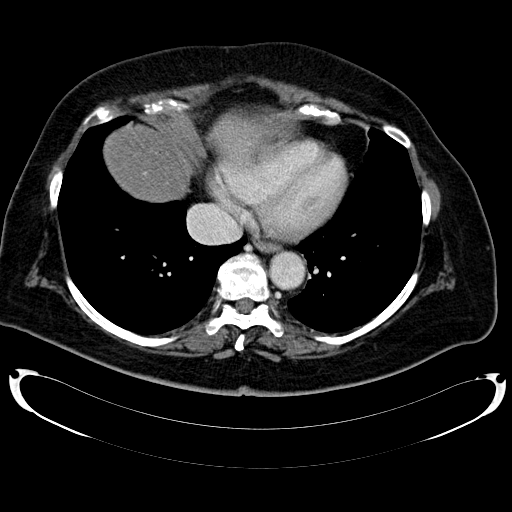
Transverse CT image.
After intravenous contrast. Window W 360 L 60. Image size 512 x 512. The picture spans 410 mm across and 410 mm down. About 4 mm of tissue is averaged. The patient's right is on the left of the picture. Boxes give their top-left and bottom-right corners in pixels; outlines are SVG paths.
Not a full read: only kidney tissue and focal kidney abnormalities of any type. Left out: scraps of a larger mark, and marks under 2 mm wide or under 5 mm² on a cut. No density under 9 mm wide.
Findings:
No kidney is on this slice, which lies roughly 11 cm above the level of the kidney.